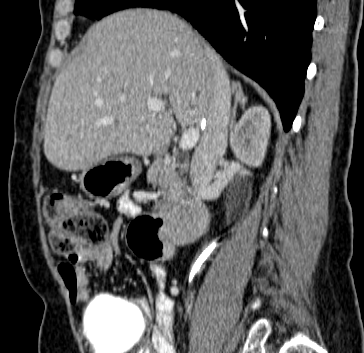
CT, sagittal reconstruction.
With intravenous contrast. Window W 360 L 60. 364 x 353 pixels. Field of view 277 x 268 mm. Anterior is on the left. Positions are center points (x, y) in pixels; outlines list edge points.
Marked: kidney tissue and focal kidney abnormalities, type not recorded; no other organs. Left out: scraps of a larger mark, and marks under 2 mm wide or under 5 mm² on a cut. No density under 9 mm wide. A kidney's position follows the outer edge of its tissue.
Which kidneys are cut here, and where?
Right kidney tissue: outline (254, 107) (266, 109) (271, 119) (264, 158) (258, 166) (248, 166) (237, 156) (235, 156) (235, 153) (231, 148) (230, 138) (232, 130) (237, 122) (247, 111).
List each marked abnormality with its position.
No focal abnormality is marked in the right kidney on this image.